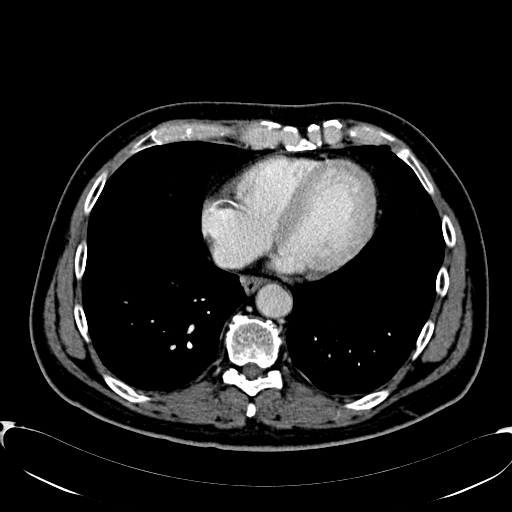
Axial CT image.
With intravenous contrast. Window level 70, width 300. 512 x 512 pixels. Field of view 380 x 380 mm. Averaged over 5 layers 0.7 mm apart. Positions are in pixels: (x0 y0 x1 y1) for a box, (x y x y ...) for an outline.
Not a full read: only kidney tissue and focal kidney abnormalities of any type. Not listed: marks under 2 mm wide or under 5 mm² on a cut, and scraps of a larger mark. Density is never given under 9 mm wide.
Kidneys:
No kidney is on this slice, which lies roughly 7 cm above the level of the kidney.